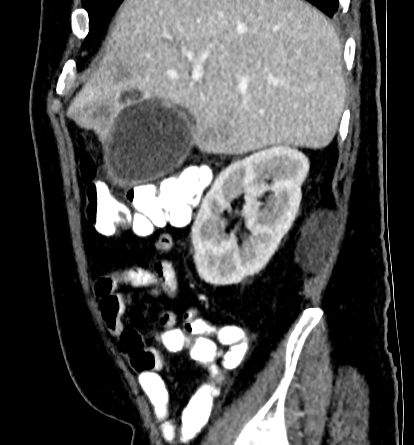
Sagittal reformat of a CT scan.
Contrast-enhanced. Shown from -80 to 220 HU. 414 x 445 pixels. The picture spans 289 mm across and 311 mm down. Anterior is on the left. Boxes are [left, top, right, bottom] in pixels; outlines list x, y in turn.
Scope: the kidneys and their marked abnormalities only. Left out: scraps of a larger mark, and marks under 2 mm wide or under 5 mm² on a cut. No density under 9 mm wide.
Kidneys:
Right kidney tissue: outline [276, 146, 286, 146, 293, 148, 304, 154, 309, 162, 306, 180, 301, 189, 301, 207, 295, 217, 295, 222, 284, 236, 278, 250, 269, 261, 266, 267, 260, 273, 246, 279, 239, 284, 209, 284, 201, 278, 198, 272, 194, 257, 195, 250, 192, 241, 193, 228, 196, 222, 197, 214, 203, 201, 220, 172, 229, 165, 239, 159, 248, 157, 254, 153].
Right renal focal lesion, at [189, 244, 196, 253]; only its edge is cut here.